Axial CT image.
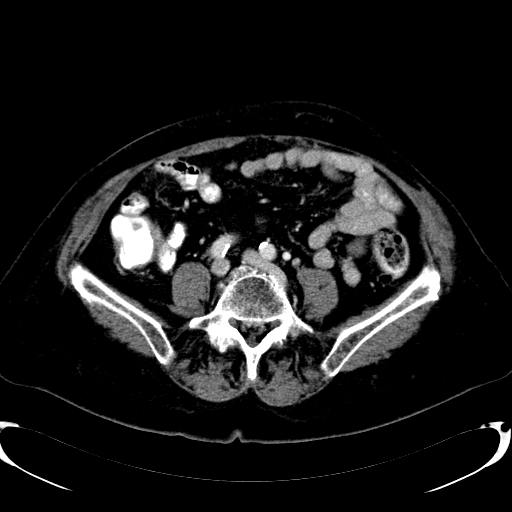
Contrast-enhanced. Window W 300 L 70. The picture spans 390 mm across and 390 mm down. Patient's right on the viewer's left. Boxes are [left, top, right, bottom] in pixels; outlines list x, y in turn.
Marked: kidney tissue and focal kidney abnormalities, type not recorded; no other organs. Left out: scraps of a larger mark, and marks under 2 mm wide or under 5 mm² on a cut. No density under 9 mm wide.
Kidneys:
This slice is about 3 cm below the level of the kidney and shows no kidney.